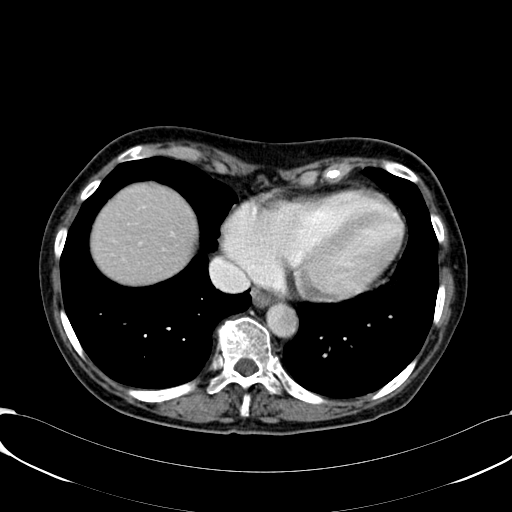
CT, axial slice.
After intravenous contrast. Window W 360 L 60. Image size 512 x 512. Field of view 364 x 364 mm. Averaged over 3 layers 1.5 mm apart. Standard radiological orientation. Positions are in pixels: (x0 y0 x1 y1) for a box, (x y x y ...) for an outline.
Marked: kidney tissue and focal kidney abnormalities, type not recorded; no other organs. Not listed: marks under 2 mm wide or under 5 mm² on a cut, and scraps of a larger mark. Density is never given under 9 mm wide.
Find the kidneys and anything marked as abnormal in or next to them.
This slice is roughly 8 cm above the level of the kidneys and shows no kidney.